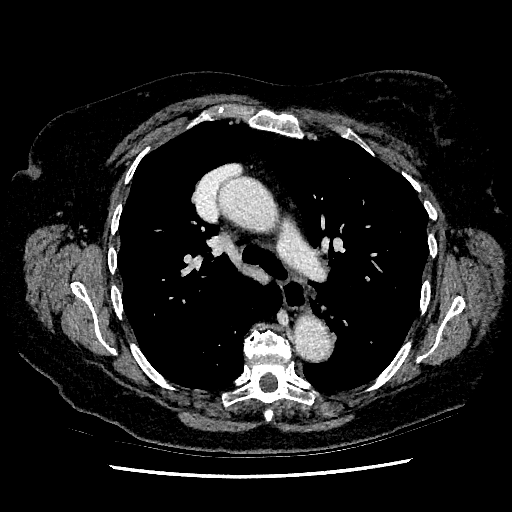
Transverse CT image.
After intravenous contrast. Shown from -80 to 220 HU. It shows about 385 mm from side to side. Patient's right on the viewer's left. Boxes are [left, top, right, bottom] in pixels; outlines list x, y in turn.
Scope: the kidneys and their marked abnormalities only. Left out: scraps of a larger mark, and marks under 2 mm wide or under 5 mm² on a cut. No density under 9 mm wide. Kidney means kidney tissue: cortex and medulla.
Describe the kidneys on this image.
The slice lies above the level of the kidneys, by about 12 cm; no kidney tissue is cut.